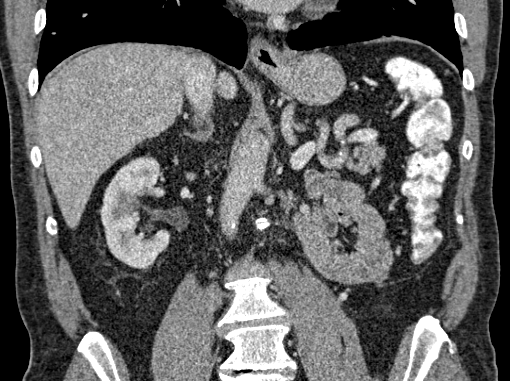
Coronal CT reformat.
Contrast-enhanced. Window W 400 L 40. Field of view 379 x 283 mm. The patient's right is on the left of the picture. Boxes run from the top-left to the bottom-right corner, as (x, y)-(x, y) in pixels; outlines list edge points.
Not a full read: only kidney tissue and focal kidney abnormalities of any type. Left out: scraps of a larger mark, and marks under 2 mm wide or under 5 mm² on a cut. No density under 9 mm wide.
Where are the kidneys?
Right kidney tissue: (98, 155)-(171, 271). The left renal fossa holds no kidney.
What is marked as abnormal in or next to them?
The right kidney shows no marked lesion here.